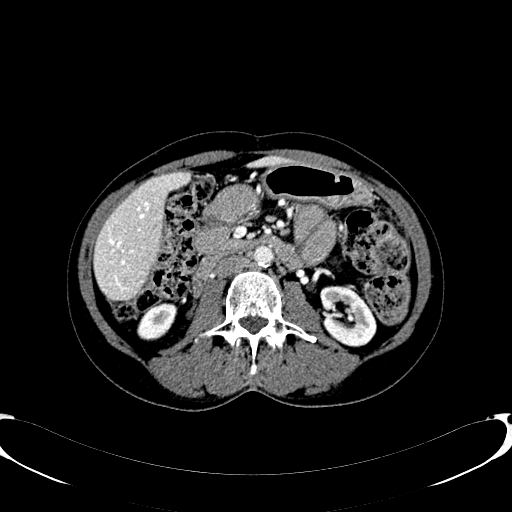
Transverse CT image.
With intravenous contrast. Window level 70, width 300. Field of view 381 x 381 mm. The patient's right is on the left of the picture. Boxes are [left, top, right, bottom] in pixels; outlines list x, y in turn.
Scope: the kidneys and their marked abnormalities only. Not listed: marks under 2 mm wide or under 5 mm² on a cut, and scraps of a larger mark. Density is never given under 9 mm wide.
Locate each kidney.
The right renal parenchyma is at [136, 302, 178, 342], cut through its lower third. Left kidney tissue: [318, 284, 379, 349].
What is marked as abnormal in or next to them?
No focal abnormality is marked in either kidney on this image.